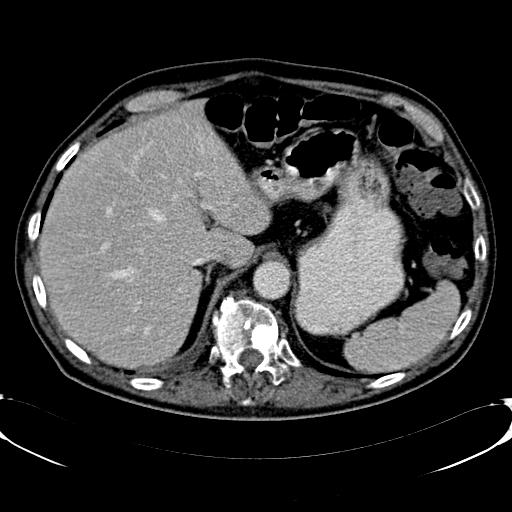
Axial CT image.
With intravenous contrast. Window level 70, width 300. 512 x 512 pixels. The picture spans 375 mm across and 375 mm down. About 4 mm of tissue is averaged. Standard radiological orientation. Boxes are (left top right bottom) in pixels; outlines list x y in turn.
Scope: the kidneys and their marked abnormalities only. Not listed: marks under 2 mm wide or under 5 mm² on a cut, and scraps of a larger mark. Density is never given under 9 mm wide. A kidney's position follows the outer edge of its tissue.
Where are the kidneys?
This slice is less than 3 cm above the level of the kidneys and shows no kidney.
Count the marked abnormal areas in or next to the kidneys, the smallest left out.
None.